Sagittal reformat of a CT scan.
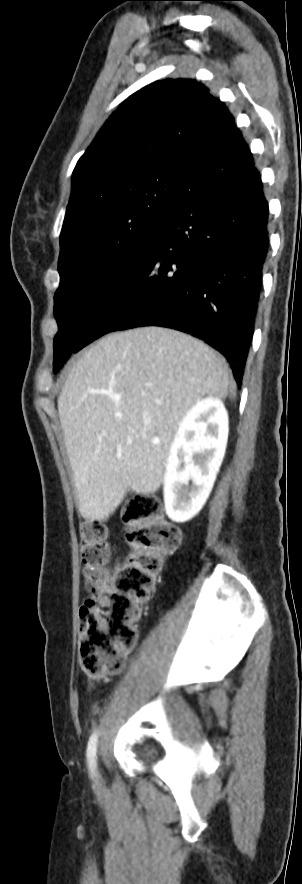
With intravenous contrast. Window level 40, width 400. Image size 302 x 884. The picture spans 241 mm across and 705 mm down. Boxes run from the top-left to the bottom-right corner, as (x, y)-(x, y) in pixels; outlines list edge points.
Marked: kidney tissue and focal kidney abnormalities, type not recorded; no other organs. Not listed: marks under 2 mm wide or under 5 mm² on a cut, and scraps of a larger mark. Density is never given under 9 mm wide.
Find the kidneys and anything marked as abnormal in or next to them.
The right renal parenchyma is at (161, 396)-(231, 524).
No focal abnormality is marked in the right kidney on this image.